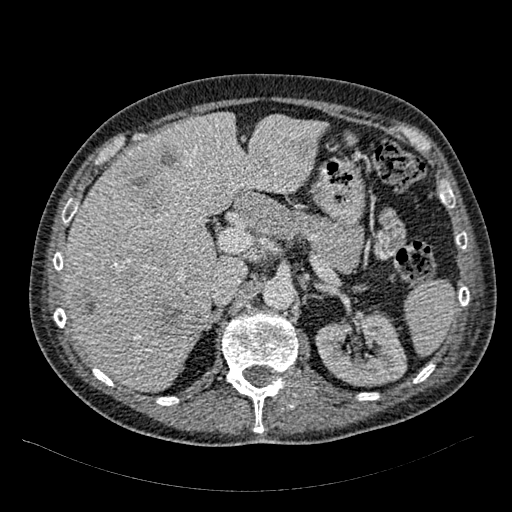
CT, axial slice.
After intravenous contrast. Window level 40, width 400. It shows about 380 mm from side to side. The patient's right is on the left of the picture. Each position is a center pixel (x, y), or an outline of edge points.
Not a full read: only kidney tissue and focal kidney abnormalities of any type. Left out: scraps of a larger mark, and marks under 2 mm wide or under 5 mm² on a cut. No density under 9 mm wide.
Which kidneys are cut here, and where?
No right kidney on this image. Left kidney tissue: outline (376, 314) (384, 314) (388, 318) (390, 324) (398, 337) (406, 357) (406, 373) (401, 379) (397, 381) (384, 382) (384, 384) (367, 386) (353, 386) (343, 380) (337, 380) (328, 372) (321, 361) (315, 341) (317, 333) (326, 325) (348, 324) (350, 331) (344, 337) (344, 339) (341, 339) (341, 352) (352, 363) (359, 364) (367, 359) (379, 355) (382, 352) (382, 349) (377, 345) (376, 342) (365, 335) (362, 327) (362, 322) (364, 319).
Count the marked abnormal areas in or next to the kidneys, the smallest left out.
None.
No focal abnormality is marked in the left kidney on this image.